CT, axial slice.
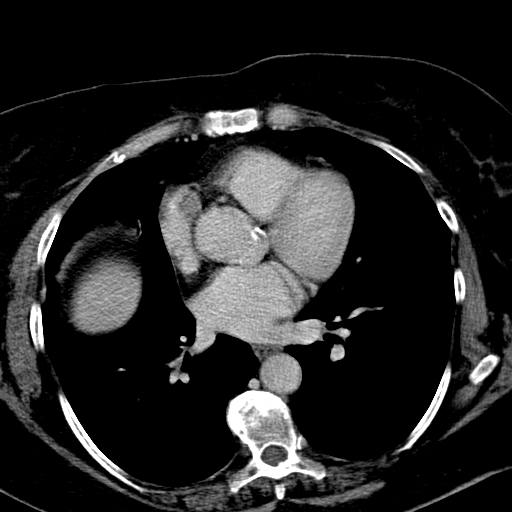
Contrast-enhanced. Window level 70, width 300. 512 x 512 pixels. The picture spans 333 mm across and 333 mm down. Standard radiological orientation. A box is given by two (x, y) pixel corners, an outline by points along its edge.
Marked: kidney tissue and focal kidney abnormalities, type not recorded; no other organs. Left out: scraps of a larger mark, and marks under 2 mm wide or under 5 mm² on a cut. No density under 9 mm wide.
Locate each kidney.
The slice lies above the level of the kidneys, by roughly 11 cm; no kidney tissue is cut.
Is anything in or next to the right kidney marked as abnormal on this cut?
No.
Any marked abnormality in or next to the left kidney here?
No.